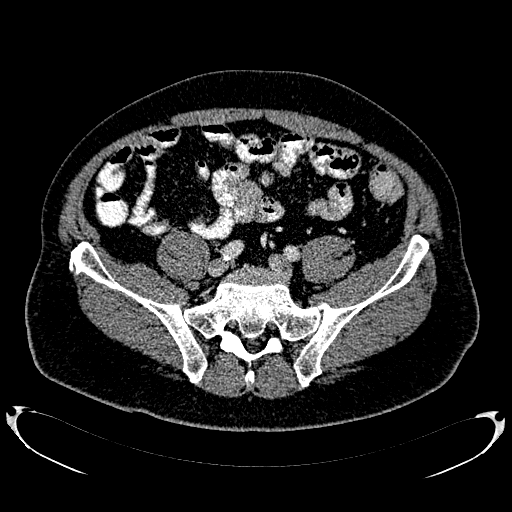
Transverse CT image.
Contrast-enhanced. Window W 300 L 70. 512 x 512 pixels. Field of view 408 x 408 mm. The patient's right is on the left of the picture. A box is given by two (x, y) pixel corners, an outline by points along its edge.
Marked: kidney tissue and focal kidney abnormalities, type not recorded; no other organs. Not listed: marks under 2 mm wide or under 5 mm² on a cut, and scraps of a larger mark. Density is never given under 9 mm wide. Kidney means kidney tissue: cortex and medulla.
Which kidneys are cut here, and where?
No kidney is on this slice, which lies about 4 cm below the level of the kidneys.
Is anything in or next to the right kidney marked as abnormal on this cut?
No.
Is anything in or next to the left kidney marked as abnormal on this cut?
No.